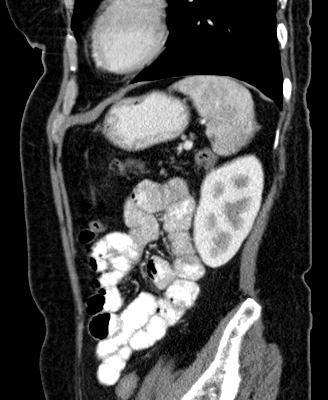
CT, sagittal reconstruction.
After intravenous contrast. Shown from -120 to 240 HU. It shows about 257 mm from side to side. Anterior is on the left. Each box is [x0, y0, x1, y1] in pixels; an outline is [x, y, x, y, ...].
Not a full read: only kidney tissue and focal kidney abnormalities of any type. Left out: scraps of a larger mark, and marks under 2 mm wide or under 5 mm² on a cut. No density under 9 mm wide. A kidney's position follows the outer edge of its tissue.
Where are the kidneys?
The left renal parenchyma is at [192, 154, 266, 270].
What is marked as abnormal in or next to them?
No focal abnormality is marked in the left kidney on this image.